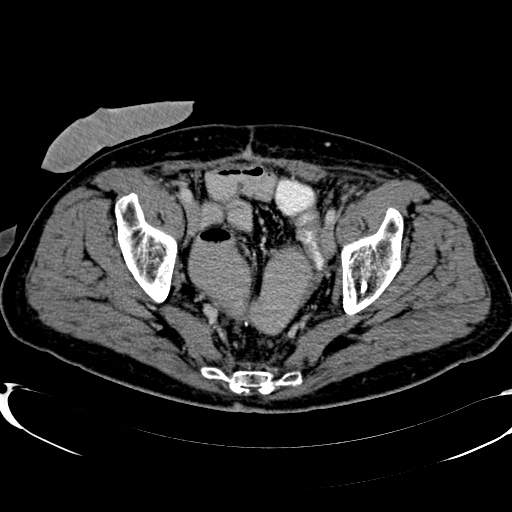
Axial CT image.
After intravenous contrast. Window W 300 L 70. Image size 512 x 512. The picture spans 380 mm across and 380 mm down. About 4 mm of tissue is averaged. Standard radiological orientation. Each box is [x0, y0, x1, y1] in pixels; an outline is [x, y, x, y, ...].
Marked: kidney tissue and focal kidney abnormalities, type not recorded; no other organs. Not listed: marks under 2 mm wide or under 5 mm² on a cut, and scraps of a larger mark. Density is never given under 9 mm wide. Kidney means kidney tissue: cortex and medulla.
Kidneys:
This slice is about 11 cm below the level of the kidney and shows no kidney.